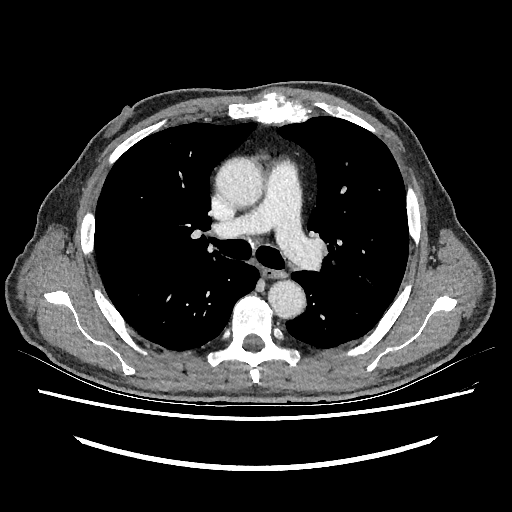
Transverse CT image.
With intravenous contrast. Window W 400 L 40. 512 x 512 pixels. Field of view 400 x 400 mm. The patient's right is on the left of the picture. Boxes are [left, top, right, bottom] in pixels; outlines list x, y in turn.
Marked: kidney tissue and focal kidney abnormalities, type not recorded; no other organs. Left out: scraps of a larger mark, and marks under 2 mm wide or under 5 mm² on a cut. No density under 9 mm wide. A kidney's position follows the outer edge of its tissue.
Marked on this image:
No kidney is on this slice, which lies roughly 14 cm above the level of the kidneys.